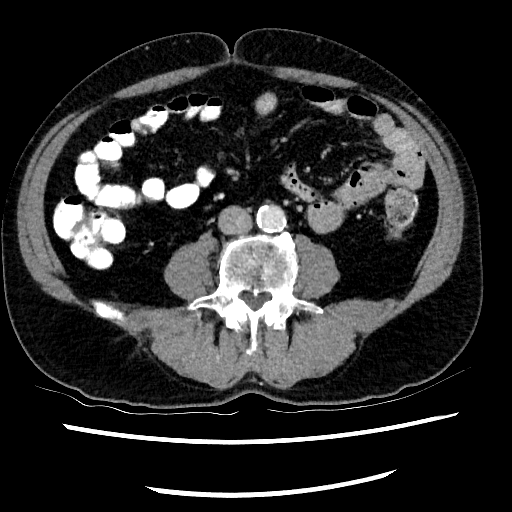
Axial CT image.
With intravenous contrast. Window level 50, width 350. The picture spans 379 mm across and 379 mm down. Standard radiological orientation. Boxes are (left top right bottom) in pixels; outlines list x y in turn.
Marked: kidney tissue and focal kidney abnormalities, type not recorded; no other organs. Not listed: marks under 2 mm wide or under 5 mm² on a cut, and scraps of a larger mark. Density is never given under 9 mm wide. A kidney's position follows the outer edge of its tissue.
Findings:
This slice is less than 3 cm below the level of the kidneys and shows no kidney.